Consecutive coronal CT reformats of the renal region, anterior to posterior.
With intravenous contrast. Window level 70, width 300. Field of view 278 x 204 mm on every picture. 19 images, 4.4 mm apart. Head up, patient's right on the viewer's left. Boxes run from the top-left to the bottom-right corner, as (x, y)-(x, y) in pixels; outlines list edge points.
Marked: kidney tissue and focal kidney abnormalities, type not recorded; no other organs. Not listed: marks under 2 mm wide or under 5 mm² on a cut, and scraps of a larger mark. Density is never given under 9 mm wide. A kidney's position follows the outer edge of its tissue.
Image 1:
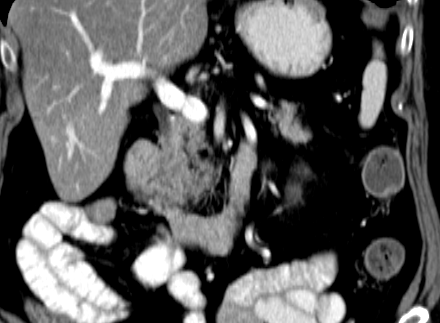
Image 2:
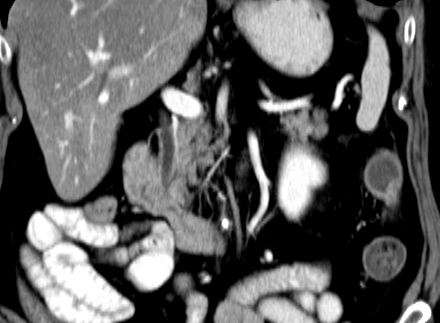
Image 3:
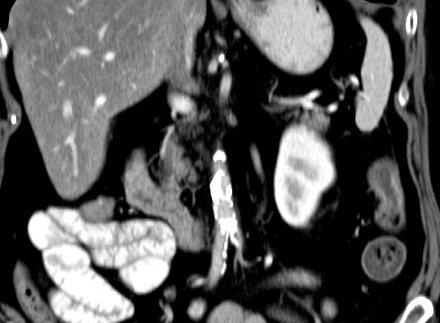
Left kidney: first seen on image 2. Image 3: left kidney (272, 127)-(336, 227). Images 1 to 3: no abnormality recorded.
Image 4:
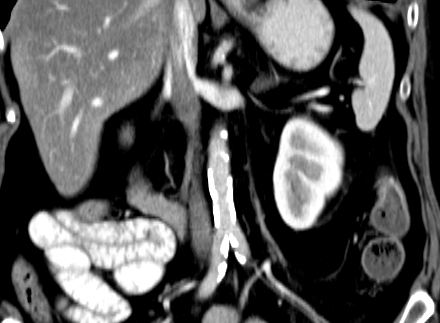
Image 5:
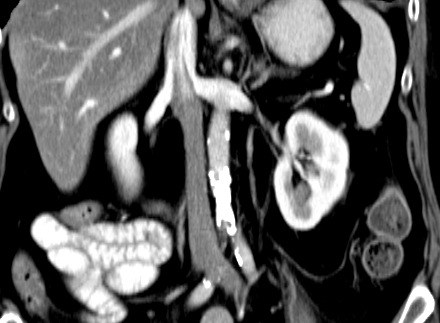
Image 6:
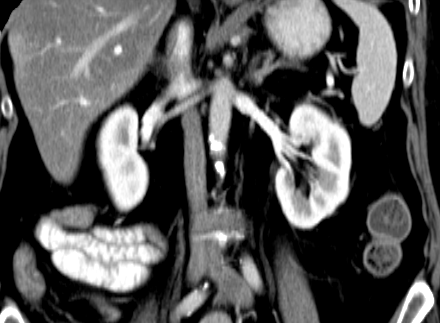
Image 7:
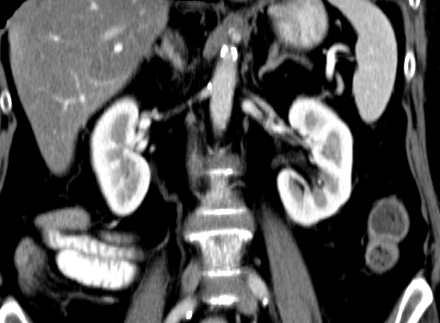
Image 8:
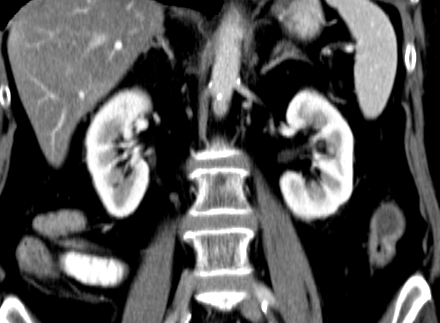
The right kidney comes into view on image 5. On image 7, right kidney (90, 98)-(153, 217) and left kidney (277, 97)-(354, 226). No abnormality is marked on images 4 to 8.
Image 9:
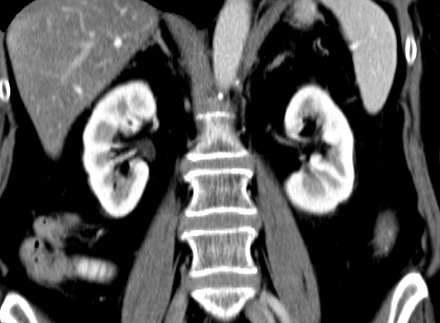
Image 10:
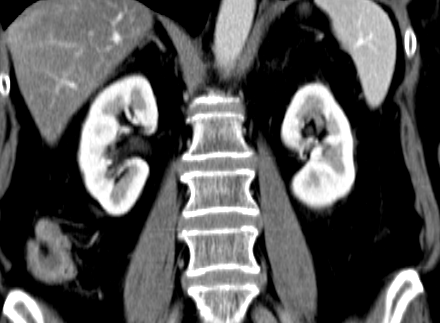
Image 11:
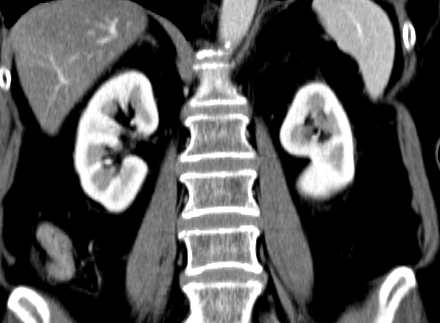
On image 9, right kidney (82, 80)-(157, 220) and left kidney (284, 84)-(356, 215). No abnormality is marked on images 9 to 11.
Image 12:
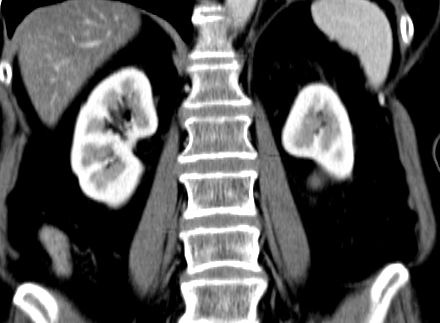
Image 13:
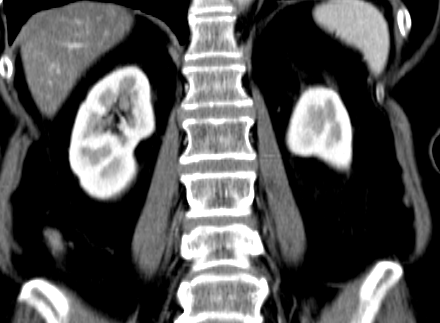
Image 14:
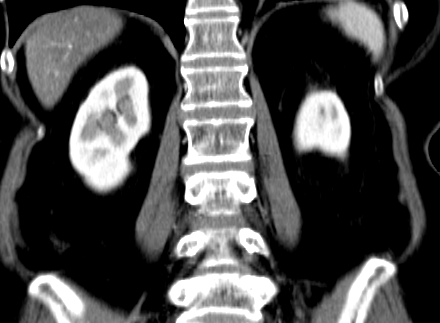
Image 12: right kidney (69, 66)-(160, 207) and left kidney (281, 81)-(356, 180). Images 12 to 14: no abnormality recorded.
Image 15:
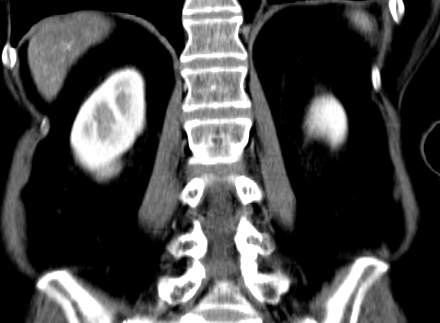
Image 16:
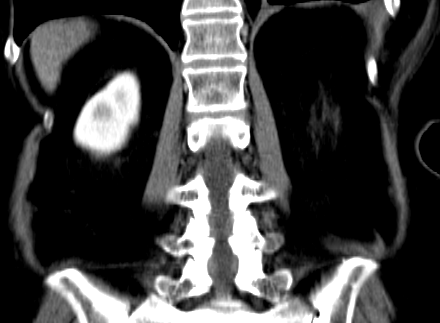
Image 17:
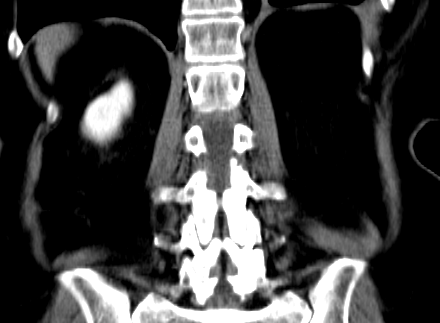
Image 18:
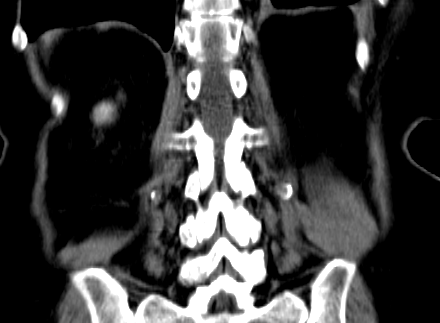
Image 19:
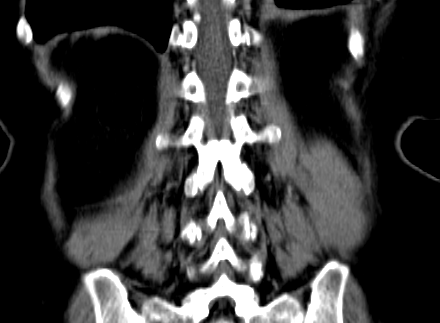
Image 15: right kidney (69, 67)-(146, 171) and left kidney (307, 97)-(348, 143). Images 15 to 19: no abnormality recorded. Left kidney: last seen on image 15. Right kidney: last seen on image 18.
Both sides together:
The right kidney measures about 10 cm from pole to pole (tissue volume about 110 mL), with no marked abnormalities.
Left kidney: about 10 cm long, about 110 mL of kidney tissue, no marked abnormalities.